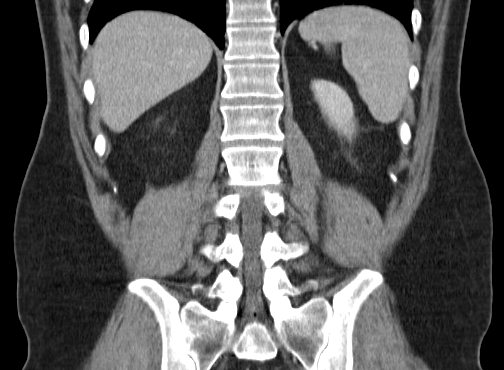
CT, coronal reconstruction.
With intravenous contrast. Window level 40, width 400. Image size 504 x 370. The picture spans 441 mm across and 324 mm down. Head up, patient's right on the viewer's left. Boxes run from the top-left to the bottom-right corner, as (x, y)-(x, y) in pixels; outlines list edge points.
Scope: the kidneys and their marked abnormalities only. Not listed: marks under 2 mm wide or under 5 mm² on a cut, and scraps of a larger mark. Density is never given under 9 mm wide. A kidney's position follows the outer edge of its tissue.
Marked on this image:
The right kidney is not seen on this cut. Left kidney tissue: outline (319, 80) (332, 82) (347, 92) (354, 110) (351, 123) (351, 124) (354, 127) (351, 132) (339, 132) (336, 130) (333, 127) (334, 124) (323, 112) (320, 101) (313, 84) (315, 81).
No focal abnormality is marked in the left kidney on this image.